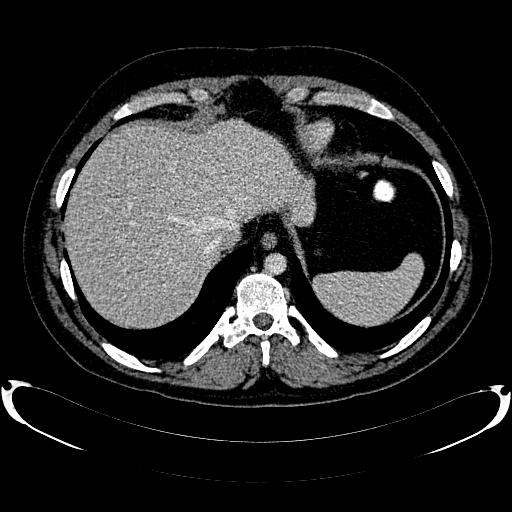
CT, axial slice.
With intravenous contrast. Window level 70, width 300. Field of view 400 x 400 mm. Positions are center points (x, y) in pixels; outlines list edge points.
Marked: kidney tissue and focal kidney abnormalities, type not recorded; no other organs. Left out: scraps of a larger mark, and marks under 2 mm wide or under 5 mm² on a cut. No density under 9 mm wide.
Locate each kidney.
This slice is about 6 cm above the level of the kidneys and shows no kidney.
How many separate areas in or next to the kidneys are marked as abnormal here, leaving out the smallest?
None.